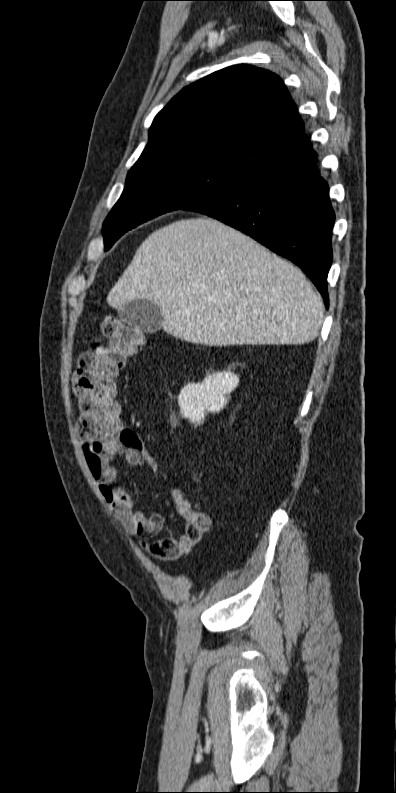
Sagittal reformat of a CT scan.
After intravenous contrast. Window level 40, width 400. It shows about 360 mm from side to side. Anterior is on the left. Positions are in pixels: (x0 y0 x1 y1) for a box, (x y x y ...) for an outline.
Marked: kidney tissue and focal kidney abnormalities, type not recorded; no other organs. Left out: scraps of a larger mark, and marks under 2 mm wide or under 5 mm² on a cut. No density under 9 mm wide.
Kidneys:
Right kidney tissue: outline (217 371 235 372 238 374 239 377 237 379 238 381 235 391 231 394 225 395 225 399 227 402 225 403 225 405 220 407 219 410 214 414 206 412 205 417 201 420 199 424 192 424 189 419 184 417 183 413 178 407 180 399 179 392 183 387 187 386 186 384 193 384 195 382 202 381 210 374 213 374).
The right kidney shows no marked focal abnormality here.